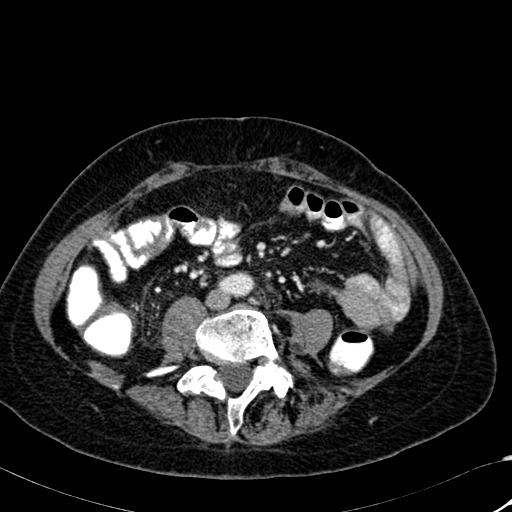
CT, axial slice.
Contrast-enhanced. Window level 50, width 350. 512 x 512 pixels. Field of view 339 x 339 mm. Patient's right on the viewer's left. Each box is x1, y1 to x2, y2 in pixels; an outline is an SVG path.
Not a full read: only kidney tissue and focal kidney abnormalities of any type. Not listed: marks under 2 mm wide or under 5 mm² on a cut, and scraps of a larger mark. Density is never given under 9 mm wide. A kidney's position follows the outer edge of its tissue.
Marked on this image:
This slice is less than 3 cm below the level of the kidney and shows no kidney.